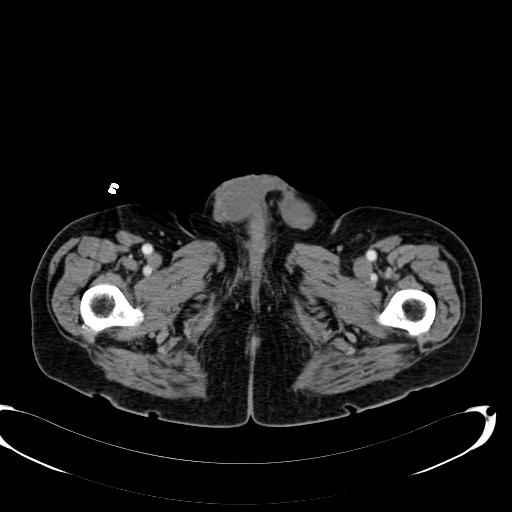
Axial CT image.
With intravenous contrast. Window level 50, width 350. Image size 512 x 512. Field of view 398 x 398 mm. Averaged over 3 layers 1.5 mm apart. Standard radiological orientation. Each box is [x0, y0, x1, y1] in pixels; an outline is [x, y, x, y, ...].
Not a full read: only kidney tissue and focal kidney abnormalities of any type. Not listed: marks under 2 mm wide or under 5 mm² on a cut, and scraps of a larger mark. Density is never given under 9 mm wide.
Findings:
This slice is roughly 27 cm below the level of the kidneys and shows no kidney.